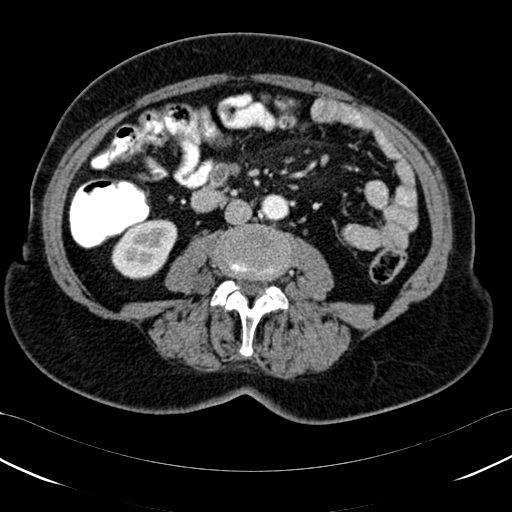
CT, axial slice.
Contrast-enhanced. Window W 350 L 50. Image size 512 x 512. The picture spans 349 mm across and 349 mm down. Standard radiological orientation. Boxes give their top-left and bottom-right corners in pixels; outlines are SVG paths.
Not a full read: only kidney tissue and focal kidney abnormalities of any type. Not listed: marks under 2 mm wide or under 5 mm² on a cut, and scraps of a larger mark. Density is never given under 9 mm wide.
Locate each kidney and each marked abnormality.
Right kidney tissue: outline M153 220H169L170 222L175 224L176 231L178 232L175 244L170 249L169 255L167 256L166 263L157 273L152 274L150 277H145L144 279H134L133 277L125 276L121 271L117 270L114 266V246L132 227H135L138 224L152 222Z, cut through its lower pole. No left kidney on this image.
No lesion is recorded in the right kidney on this cut.